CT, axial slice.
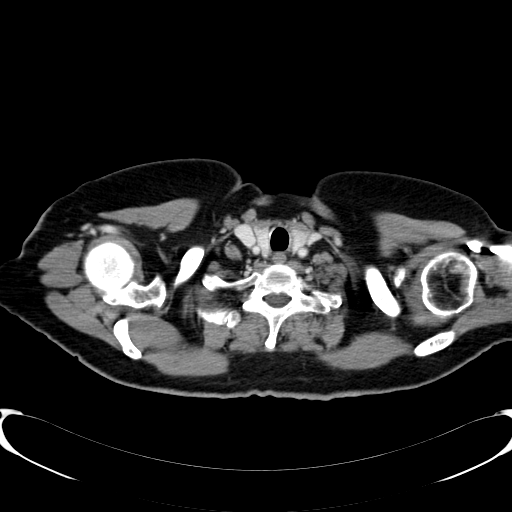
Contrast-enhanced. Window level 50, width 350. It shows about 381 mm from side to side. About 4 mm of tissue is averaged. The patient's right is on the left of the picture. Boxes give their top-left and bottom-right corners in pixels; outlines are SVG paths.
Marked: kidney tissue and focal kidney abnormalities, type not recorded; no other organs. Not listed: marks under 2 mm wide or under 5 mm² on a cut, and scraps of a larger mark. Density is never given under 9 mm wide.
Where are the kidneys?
The slice lies above the level of the kidneys, by about 29 cm; no kidney tissue is cut.
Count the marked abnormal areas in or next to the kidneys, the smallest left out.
None.